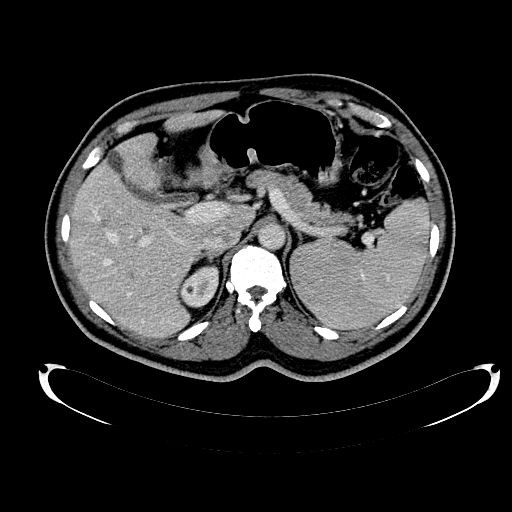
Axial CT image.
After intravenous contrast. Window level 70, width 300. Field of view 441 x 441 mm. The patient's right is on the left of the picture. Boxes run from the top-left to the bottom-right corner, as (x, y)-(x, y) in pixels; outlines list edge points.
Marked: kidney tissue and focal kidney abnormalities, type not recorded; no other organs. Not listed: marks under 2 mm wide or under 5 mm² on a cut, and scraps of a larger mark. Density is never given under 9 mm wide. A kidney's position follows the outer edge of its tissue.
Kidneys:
The right renal parenchyma is at (178, 265)-(220, 309); the slice crosses its upper pole. No left kidney on this image.
[{"finding": "focal lesion", "kidney": "right", "site": "lateral part", "size": "7 mm", "location": "(185, 284)-(194, 294)"}]